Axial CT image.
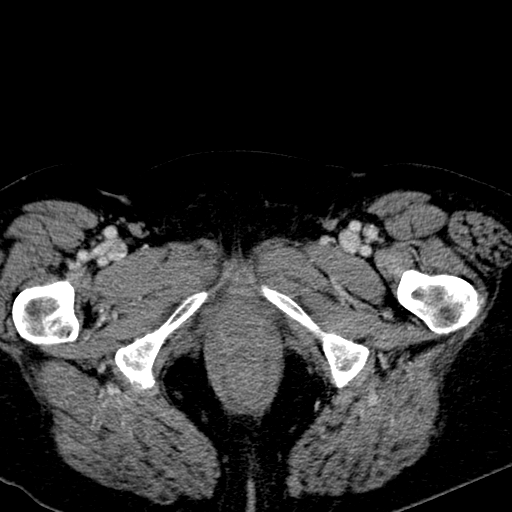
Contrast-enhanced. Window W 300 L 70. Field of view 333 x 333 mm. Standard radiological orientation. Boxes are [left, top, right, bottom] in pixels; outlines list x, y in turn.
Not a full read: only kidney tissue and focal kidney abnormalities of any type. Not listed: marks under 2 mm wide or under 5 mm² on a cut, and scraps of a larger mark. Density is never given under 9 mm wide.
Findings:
No kidney is on this slice, which lies about 20 cm below the level of the kidneys.